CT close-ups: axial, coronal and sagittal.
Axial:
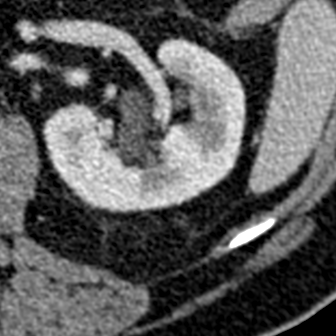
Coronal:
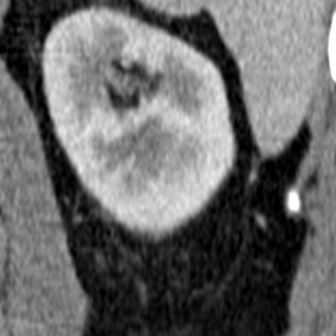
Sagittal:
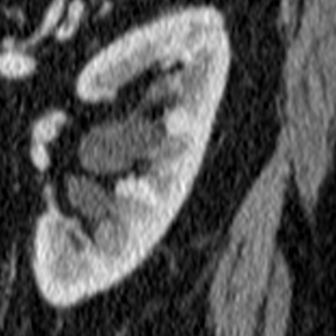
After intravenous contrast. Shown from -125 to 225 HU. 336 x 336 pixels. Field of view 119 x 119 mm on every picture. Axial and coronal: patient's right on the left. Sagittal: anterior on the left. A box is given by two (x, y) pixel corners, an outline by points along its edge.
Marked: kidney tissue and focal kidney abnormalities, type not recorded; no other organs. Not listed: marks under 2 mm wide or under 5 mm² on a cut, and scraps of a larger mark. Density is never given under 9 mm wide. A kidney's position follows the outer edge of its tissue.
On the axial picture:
Left kidney tissue: outline (178, 39) (188, 40) (196, 43) (196, 45) (202, 49) (213, 51) (213, 53) (224, 60) (224, 62) (235, 71) (237, 77) (241, 79) (244, 87) (246, 119) (244, 121) (244, 134) (241, 140) (241, 150) (237, 152) (235, 167) (229, 171) (228, 176) (221, 179) (215, 187) (211, 187) (207, 193) (196, 198) (189, 198) (187, 202) (181, 204) (174, 204) (168, 207) (154, 207) (152, 209) (106, 209) (104, 207) (96, 207) (88, 204) (84, 198) (80, 198) (75, 191) (62, 180) (58, 170) (54, 167) (49, 152) (49, 143) (45, 141) (45, 123) (48, 122) (51, 119) (52, 114) (56, 114) (61, 107) (67, 105) (87, 105) (97, 115) (99, 123) (103, 125) (107, 131) (105, 141) (108, 147) (111, 148) (126, 165) (133, 168) (140, 168) (142, 166) (150, 165) (152, 161) (158, 161) (164, 134) (168, 132) (170, 126) (186, 125) (192, 121) (192, 109) (187, 98) (181, 94) (181, 88) (183, 86) (175, 77) (169, 75) (168, 72) (162, 68) (159, 62) (159, 49) (162, 43) (165, 40); the slice crosses its middle third.
No focal abnormality is marked in the left kidney on this image.
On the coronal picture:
Left kidney tissue: outline (96, 3) (110, 6) (115, 10) (124, 10) (135, 18) (141, 19) (151, 27) (159, 27) (171, 35) (179, 36) (213, 62) (223, 83) (228, 108) (228, 117) (235, 144) (235, 159) (232, 169) (205, 207) (174, 230) (163, 232) (161, 234) (135, 230) (126, 226) (106, 212) (97, 199) (83, 186) (74, 165) (60, 143) (53, 125) (50, 106) (44, 90) (44, 46) (51, 34) (52, 28) (60, 19) (73, 11) (80, 10).
The left kidney shows no marked focal abnormality here.
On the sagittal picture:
Left kidney tissue: outline (198, 6) (208, 6) (221, 13) (225, 25) (226, 37) (230, 42) (230, 64) (228, 73) (224, 80) (222, 96) (218, 101) (215, 111) (213, 127) (209, 131) (204, 157) (185, 201) (173, 217) (167, 230) (158, 243) (151, 250) (150, 254) (143, 259) (141, 264) (129, 276) (122, 281) (117, 282) (111, 288) (101, 291) (94, 297) (87, 298) (76, 305) (67, 308) (53, 306) (42, 297) (32, 271) (33, 239) (35, 228) (41, 214) (51, 213) (56, 217) (66, 219) (73, 223) (78, 231) (86, 237) (90, 237) (93, 234) (97, 223) (111, 216) (115, 202) (116, 189) (123, 180) (129, 179) (144, 170) (148, 162) (148, 153) (150, 148) (156, 145) (164, 135) (166, 118) (175, 101) (175, 98) (169, 89) (168, 80) (179, 67) (176, 63) (172, 63) (144, 70) (130, 79) (113, 99) (82, 98) (77, 93) (78, 78) (87, 64) (93, 60) (98, 53) (119, 37) (127, 34) (133, 28) (141, 27) (169, 11).
No focal abnormality is recorded in the left kidney on this cut.